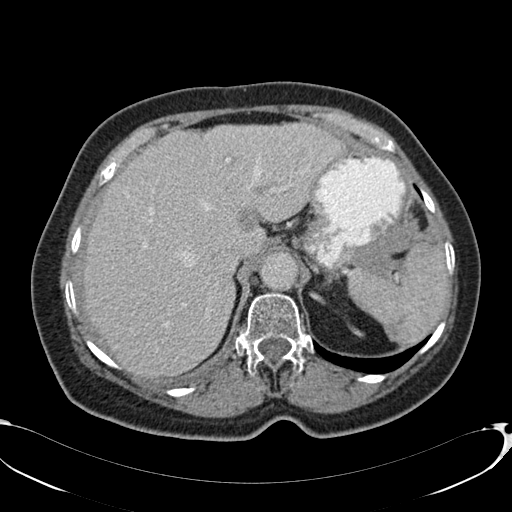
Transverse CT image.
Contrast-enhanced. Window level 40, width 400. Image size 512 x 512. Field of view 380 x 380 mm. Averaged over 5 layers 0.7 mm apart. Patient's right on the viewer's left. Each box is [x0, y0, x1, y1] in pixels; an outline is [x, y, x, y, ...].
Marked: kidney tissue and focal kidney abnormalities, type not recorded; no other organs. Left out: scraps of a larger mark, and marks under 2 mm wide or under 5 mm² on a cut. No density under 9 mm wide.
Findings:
The slice lies above the level of the kidneys, by less than 3 cm; no kidney tissue is cut.